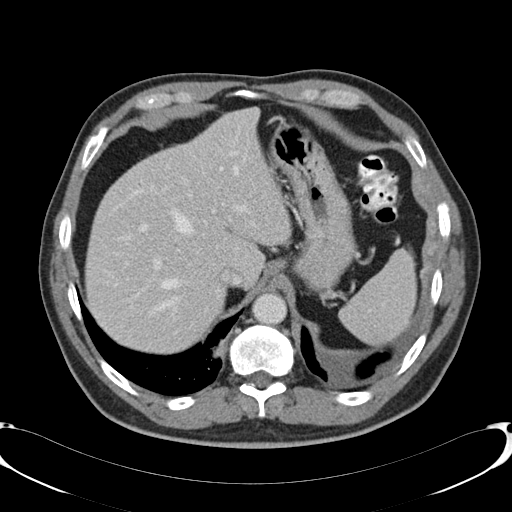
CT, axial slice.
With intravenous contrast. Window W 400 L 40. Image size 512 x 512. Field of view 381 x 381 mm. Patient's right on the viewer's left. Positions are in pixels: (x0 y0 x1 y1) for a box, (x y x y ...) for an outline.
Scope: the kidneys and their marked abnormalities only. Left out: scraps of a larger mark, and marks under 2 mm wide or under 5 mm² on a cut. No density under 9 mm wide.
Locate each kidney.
The slice lies above the level of the kidneys, by about 4 cm; no kidney tissue is cut.
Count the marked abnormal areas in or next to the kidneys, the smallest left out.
None.